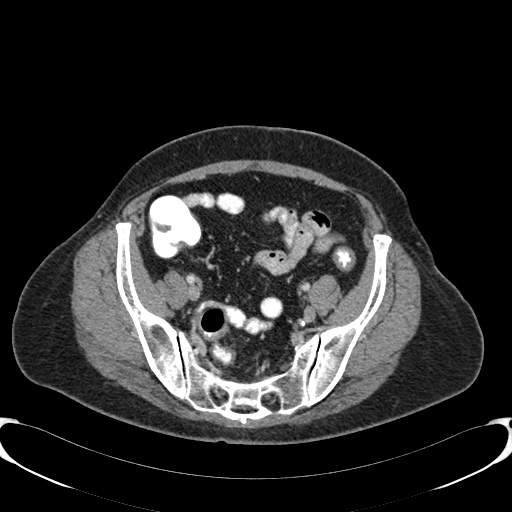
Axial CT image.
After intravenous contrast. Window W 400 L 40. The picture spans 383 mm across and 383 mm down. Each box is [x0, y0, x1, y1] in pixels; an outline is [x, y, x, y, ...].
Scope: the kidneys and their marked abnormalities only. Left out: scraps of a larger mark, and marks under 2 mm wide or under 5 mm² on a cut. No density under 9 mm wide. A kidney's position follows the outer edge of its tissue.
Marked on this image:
No kidney is on this slice, which lies roughly 9 cm below the level of the kidneys.